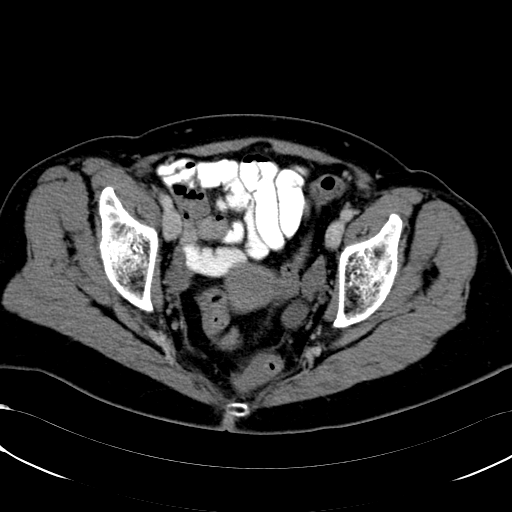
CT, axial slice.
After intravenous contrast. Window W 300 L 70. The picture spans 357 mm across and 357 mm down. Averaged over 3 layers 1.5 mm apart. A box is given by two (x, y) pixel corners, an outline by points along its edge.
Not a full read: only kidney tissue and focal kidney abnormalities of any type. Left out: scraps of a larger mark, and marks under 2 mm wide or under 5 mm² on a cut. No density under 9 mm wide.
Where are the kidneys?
This slice is roughly 10 cm below the level of the kidneys and shows no kidney.
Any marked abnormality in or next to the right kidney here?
No.
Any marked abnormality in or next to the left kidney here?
No.